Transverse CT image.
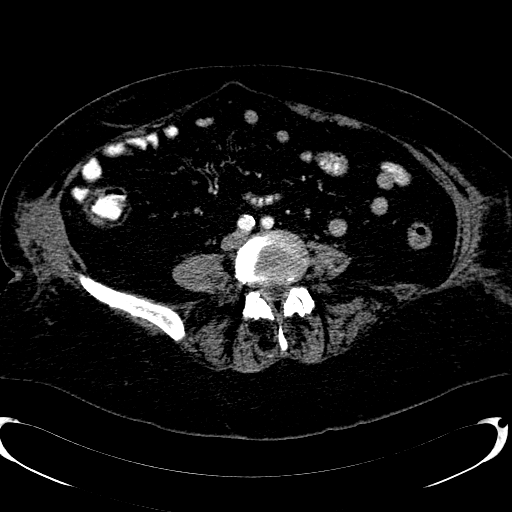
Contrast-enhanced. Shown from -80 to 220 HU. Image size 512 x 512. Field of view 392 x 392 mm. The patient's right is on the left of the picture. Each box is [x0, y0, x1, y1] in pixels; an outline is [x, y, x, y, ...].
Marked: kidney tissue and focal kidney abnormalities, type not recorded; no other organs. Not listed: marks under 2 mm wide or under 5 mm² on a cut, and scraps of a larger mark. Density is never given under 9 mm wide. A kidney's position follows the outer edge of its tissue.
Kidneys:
The slice lies below the level of the kidneys, by roughly 3 cm; no kidney tissue is cut.